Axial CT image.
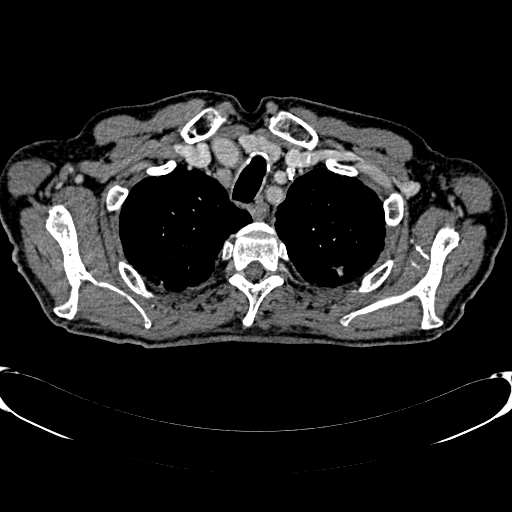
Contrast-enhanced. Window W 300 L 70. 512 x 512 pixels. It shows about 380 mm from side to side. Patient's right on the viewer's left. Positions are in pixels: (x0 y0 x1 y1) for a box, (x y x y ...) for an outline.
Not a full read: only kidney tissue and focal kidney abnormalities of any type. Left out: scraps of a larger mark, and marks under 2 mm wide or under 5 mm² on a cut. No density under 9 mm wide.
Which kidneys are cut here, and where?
No kidney is on this slice, which lies roughly 24 cm above the level of the kidneys.
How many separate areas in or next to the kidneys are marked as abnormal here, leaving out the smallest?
None.